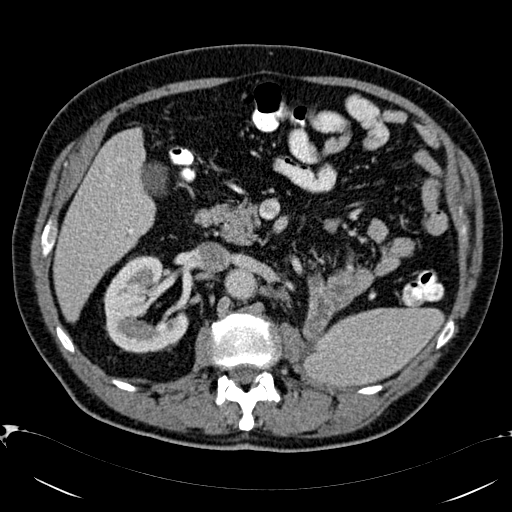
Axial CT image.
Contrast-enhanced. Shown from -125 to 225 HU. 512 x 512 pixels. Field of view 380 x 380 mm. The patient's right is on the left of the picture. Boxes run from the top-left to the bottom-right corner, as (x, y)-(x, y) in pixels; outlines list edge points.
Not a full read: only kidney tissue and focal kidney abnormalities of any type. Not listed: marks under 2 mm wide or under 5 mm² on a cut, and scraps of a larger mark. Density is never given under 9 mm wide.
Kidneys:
The right renal parenchyma is at (103, 255)-(189, 354), cut through its middle third. The left renal fossa holds no kidney.
No lesion is recorded in the right kidney on this cut.